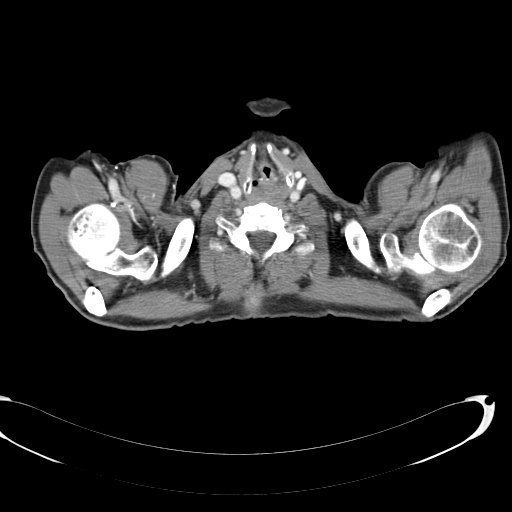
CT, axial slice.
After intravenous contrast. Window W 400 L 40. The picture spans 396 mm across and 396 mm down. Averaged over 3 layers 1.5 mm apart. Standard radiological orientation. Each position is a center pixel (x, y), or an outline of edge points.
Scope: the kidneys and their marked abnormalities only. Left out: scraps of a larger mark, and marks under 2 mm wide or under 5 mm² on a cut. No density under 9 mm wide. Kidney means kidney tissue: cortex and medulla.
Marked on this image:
This slice is about 29 cm above the level of the kidney and shows no kidney.